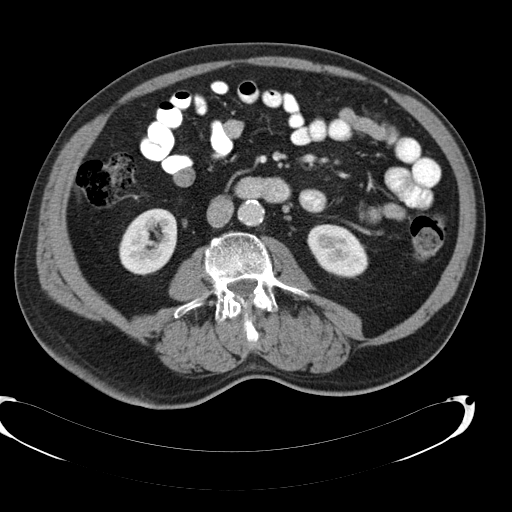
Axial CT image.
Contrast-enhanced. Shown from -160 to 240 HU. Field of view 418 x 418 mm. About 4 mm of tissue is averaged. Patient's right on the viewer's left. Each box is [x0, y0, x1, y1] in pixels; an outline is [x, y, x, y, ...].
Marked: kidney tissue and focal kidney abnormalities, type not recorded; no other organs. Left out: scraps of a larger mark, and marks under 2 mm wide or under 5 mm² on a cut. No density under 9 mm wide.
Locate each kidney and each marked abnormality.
Right kidney [118, 207, 180, 276], cut through its lower pole. The left renal parenchyma is at [305, 222, 369, 279], at the level of its lower pole.
No focal lesion is recorded in either kidney on this cut.